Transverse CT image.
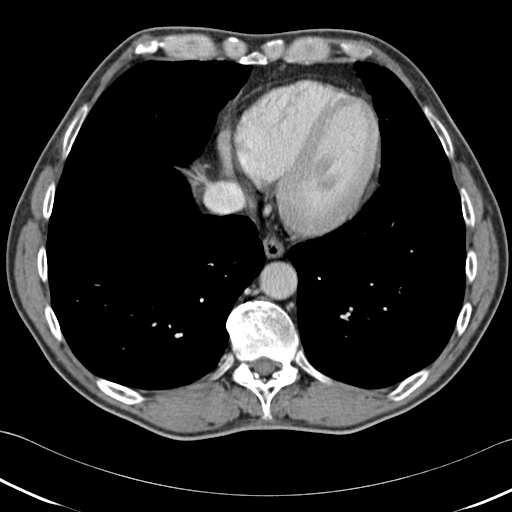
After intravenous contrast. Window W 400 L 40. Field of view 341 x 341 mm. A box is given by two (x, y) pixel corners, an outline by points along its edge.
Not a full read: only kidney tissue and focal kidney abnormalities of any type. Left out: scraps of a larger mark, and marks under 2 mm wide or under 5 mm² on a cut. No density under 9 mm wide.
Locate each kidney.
The slice lies above the level of the kidneys, by about 5 cm; no kidney tissue is cut.
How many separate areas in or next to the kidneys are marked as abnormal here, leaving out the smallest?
None.